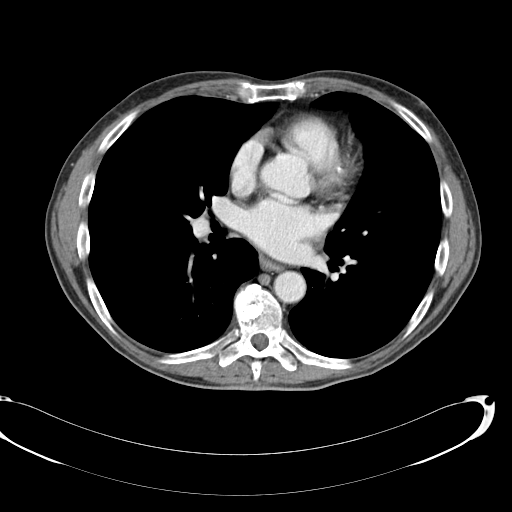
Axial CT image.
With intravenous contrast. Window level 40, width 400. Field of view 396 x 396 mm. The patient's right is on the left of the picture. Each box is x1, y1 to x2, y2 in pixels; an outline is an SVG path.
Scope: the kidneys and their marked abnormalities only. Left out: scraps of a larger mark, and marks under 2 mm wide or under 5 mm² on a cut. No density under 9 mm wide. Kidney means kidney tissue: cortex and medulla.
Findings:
This slice is about 11 cm above the level of the kidney and shows no kidney.